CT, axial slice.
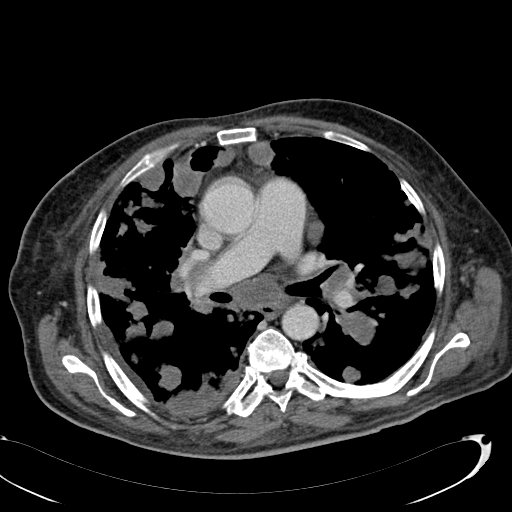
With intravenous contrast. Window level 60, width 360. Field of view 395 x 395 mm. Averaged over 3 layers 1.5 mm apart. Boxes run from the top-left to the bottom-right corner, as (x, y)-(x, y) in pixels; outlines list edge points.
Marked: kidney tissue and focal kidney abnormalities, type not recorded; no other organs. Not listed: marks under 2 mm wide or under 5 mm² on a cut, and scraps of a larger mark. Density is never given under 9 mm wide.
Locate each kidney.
The slice lies above the level of the kidneys, by about 14 cm; no kidney tissue is cut.
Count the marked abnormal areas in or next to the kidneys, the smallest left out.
None.